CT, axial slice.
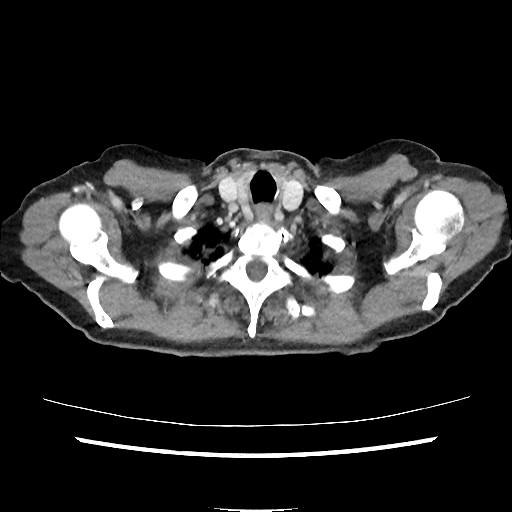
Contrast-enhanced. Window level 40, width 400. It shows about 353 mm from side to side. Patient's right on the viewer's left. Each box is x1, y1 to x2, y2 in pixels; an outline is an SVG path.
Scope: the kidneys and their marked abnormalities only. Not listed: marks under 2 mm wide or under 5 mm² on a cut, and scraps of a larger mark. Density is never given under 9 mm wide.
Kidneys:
This slice is roughly 24 cm above the level of the kidneys and shows no kidney.